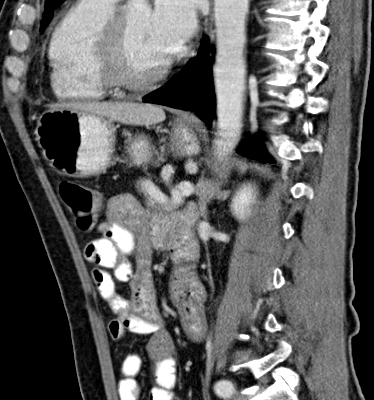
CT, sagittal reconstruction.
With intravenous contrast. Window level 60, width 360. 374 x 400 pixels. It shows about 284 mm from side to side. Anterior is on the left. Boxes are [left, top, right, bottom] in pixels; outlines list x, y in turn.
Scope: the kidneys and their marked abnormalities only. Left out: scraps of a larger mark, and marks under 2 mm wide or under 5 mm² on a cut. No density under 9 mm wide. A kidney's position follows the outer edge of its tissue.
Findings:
The left renal parenchyma is at [229, 182, 259, 222].
No abnormality is recorded in the left kidney on this cut.